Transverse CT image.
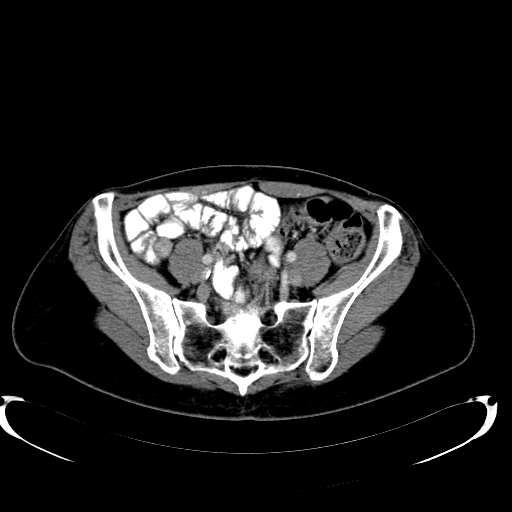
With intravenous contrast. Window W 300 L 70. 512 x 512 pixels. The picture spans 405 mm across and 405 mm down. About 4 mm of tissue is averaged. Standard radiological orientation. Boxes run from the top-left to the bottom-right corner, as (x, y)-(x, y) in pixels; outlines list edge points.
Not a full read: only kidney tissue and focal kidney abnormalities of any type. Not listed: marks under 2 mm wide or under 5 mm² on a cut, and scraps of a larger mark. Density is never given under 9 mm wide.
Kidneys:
This slice is about 9 cm below the level of the kidney and shows no kidney.